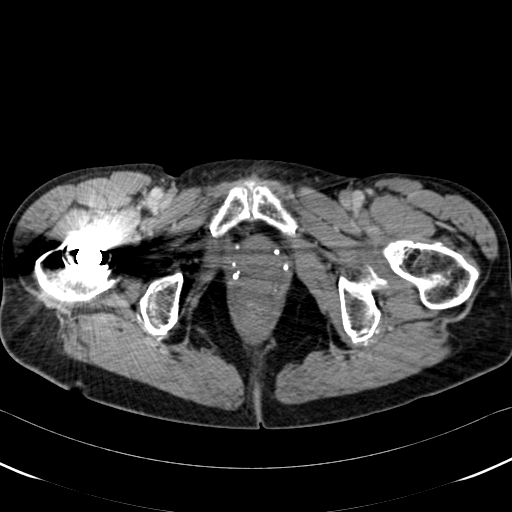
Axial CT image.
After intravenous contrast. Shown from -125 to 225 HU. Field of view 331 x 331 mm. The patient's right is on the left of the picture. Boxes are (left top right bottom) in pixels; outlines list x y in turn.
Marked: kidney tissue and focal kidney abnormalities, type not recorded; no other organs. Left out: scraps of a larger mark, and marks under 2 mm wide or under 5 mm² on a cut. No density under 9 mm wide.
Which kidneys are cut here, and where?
This slice is about 13 cm below the level of the kidneys and shows no kidney.
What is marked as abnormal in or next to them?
None.